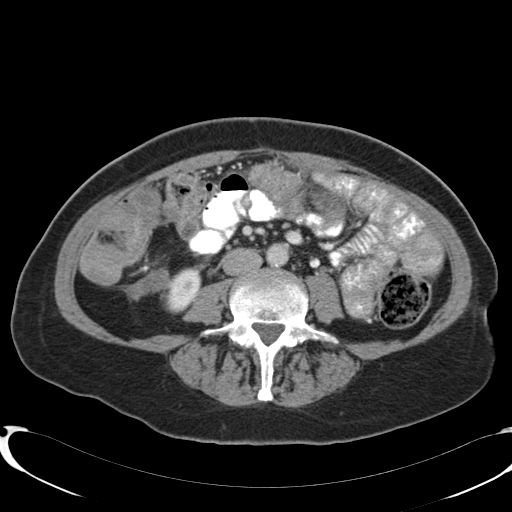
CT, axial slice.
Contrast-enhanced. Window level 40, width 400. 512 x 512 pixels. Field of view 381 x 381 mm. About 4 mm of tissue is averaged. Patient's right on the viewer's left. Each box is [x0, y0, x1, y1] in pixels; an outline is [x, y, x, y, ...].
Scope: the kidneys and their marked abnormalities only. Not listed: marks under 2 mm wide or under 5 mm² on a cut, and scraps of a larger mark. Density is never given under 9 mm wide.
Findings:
Right kidney tissue: outline [189, 267, 194, 267, 195, 269, 199, 270, 200, 275, 199, 292, 196, 295, 195, 300, 183, 312, 179, 313, 171, 312, 167, 306, 169, 281, 181, 270, 188, 269]; the slice crosses its lower pole. No left kidney on this image.
No abnormality is recorded in the right kidney on this cut.